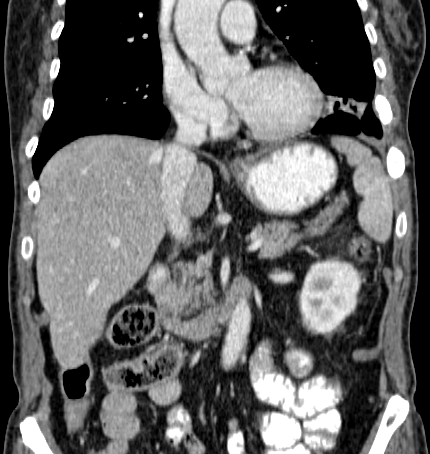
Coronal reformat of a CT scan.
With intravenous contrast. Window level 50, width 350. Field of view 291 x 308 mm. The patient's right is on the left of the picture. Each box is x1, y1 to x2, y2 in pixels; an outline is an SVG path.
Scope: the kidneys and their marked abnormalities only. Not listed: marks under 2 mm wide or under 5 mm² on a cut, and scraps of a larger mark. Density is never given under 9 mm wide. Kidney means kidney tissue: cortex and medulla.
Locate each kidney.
No right kidney on this image. Left kidney tissue: x1=297 y1=259 x2=360 y2=336.
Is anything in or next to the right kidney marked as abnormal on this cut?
No.
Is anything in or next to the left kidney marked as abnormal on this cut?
No. The left kidney shows no marked focal lesion here.